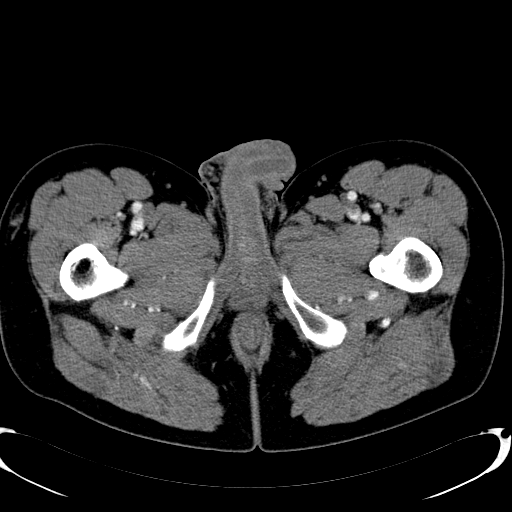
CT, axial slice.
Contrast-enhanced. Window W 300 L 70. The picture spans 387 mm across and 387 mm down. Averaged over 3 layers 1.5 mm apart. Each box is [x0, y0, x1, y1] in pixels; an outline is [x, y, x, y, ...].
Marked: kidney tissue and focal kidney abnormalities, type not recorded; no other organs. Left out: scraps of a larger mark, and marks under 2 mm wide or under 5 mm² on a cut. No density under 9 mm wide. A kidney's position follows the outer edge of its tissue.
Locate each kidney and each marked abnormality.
No kidney is on this slice, which lies about 29 cm below the level of the kidney.